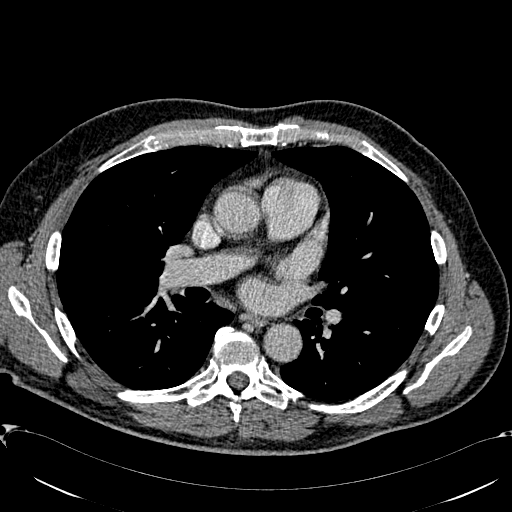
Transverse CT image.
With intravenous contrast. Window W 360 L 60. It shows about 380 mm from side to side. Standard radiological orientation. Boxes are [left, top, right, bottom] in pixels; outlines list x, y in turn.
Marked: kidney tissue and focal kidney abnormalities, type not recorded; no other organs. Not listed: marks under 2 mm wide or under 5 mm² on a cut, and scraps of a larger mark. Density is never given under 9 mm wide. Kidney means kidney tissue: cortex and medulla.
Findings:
The slice lies above the level of the kidney, by about 15 cm; no kidney tissue is cut.